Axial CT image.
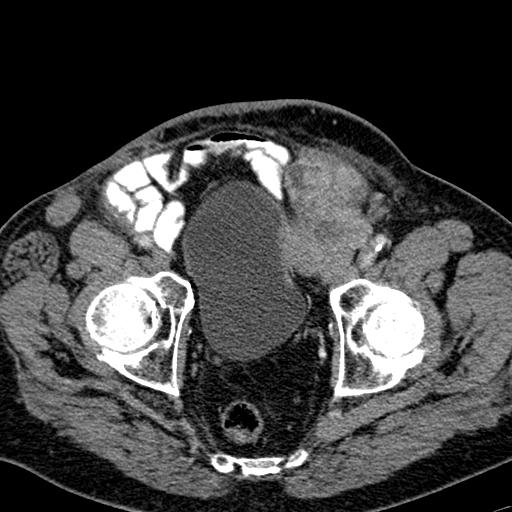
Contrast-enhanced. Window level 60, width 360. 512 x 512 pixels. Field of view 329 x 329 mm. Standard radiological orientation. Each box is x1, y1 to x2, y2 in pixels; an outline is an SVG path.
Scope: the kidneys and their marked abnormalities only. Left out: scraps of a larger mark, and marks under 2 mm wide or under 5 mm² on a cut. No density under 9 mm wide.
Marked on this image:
No kidney is on this slice, which lies about 14 cm below the level of the kidneys.